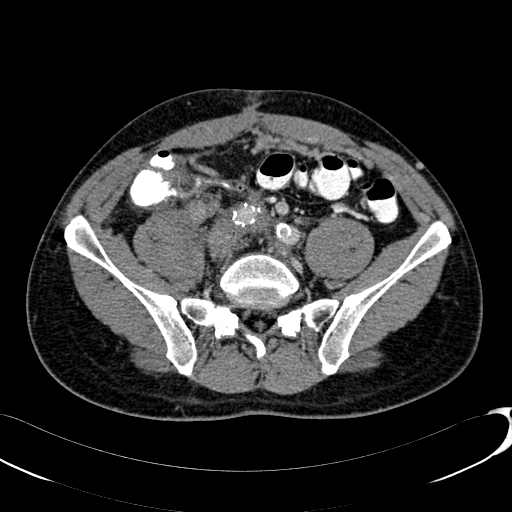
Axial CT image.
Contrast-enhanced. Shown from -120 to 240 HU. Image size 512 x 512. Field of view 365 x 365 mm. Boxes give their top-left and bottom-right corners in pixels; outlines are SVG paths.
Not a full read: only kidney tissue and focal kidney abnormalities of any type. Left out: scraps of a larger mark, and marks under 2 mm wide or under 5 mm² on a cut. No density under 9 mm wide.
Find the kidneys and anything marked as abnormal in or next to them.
No kidney is on this slice, which lies about 7 cm below the level of the kidneys.